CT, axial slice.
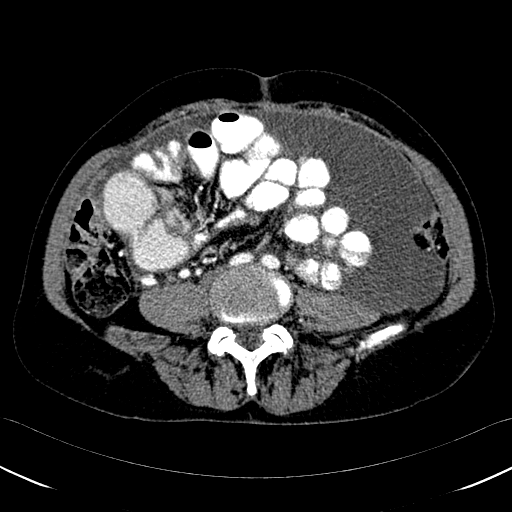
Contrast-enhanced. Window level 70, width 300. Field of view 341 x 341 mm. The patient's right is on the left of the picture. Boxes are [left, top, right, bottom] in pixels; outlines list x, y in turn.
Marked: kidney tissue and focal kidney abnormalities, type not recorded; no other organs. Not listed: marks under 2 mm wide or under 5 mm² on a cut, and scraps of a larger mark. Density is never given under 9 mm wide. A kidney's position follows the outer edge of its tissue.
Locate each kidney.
This slice is roughly 4 cm below the level of the kidneys and shows no kidney.
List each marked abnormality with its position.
None.